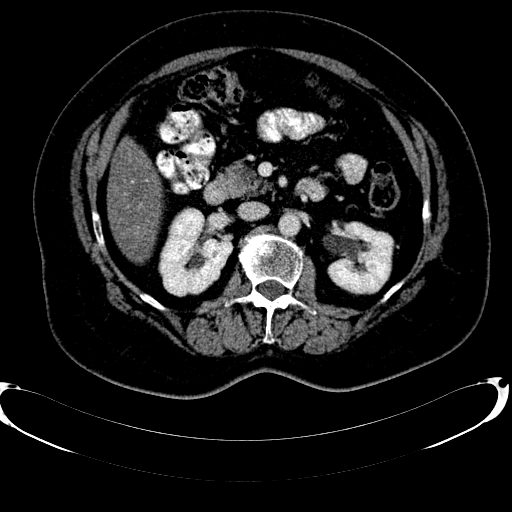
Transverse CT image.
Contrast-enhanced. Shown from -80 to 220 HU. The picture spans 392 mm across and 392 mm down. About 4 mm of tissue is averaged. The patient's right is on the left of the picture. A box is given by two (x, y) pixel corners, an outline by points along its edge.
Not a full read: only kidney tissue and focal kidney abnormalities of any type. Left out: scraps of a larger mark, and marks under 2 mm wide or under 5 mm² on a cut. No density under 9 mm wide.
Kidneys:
Right kidney tissue: (159, 207)-(235, 299), at the level of its interpolar region. Left kidney tissue: (327, 219)-(396, 295), cut through its interpolar region.
No lesion is recorded in either kidney on this cut.